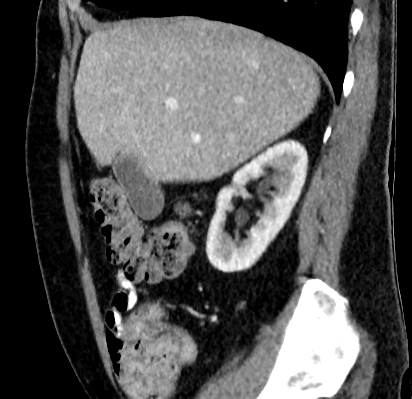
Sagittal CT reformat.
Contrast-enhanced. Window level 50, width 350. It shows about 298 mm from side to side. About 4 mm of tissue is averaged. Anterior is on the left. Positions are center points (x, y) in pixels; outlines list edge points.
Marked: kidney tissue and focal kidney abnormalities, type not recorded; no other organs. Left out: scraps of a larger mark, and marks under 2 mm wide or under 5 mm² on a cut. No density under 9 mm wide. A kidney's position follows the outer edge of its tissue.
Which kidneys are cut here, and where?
Right kidney tissue: outline (286, 141) (295, 141) (300, 143) (307, 154) (307, 172) (303, 187) (298, 194) (296, 201) (284, 224) (276, 234) (274, 239) (263, 250) (255, 262) (250, 267) (244, 269) (233, 272) (222, 271) (215, 267) (213, 263) (209, 260) (206, 251) (206, 239) (211, 222) (215, 216) (217, 198) (224, 188) (230, 188) (230, 198) (224, 213) (224, 228) (233, 240) (239, 241) (244, 239) (259, 223) (267, 202) (279, 187) (280, 183) (278, 173) (274, 169) (269, 167) (264, 168) (259, 171) (257, 176) (244, 185) (238, 184) (235, 180) (235, 176) (238, 172) (243, 170) (246, 165) (252, 160) (272, 147).
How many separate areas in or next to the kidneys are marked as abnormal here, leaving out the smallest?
None.
No focal abnormality is marked in the right kidney on this image.